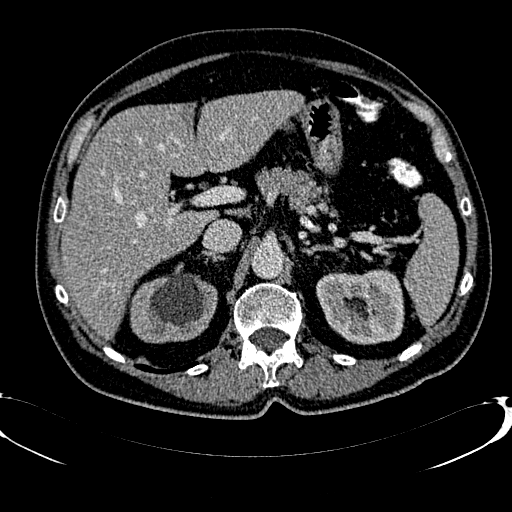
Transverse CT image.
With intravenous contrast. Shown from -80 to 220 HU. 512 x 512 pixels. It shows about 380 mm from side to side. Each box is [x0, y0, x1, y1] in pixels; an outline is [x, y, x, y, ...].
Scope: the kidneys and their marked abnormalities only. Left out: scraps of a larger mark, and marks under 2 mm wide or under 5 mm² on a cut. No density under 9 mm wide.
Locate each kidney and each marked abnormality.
Right kidney tissue: [129, 277, 220, 346]; the slice crosses its upper pole. Left kidney tissue: [314, 267, 406, 346], at the level of its upper pole.
No focal abnormality is marked in either kidney on this image.